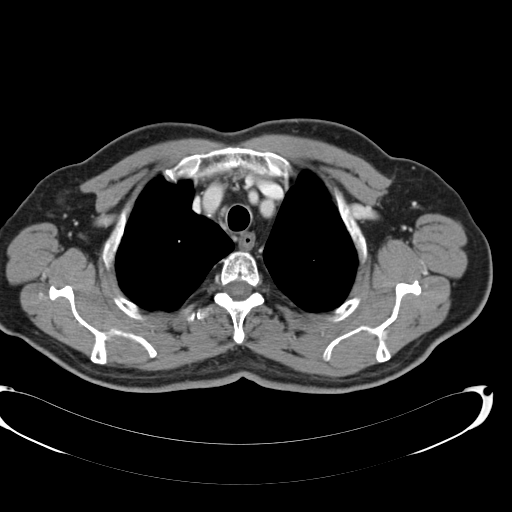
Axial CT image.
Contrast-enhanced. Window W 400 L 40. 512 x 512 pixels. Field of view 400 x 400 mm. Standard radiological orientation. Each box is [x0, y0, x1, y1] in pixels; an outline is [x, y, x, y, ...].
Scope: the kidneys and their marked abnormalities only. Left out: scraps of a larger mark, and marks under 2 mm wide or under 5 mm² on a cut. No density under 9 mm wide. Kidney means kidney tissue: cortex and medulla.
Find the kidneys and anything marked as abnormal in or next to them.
This slice is roughly 25 cm above the level of the kidney and shows no kidney.